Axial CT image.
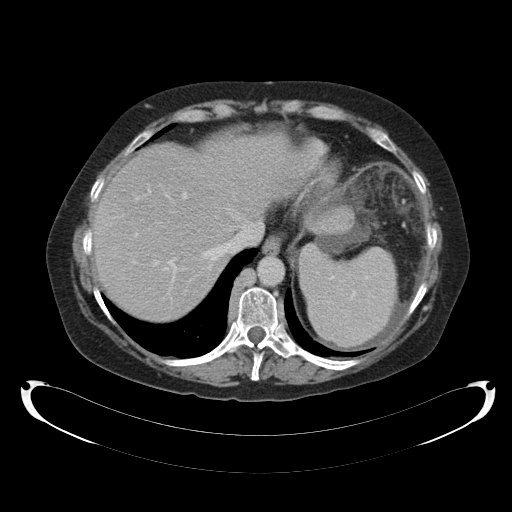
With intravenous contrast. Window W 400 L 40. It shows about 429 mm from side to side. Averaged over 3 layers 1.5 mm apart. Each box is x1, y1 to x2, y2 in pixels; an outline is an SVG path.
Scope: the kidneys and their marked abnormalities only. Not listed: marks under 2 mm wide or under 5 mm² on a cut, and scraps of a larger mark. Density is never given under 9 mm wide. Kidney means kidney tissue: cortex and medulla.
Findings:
This slice is about 4 cm above the level of the kidney and shows no kidney.